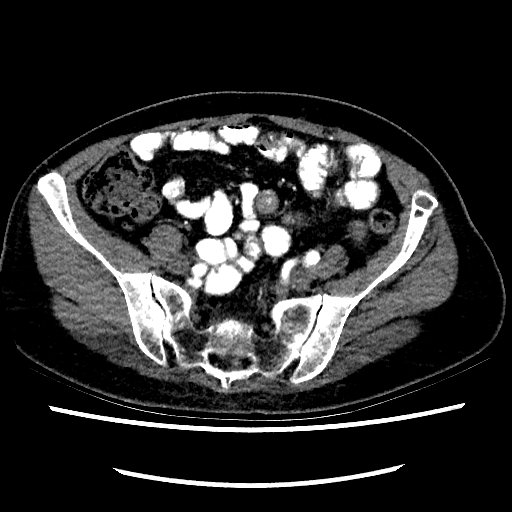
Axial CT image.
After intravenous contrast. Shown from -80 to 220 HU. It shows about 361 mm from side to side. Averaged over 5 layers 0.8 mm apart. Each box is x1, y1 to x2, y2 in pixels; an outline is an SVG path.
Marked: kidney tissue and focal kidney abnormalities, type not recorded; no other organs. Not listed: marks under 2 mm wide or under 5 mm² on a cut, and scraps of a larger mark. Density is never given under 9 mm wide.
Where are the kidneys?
This slice is roughly 5 cm below the level of the kidneys and shows no kidney.
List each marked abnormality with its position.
None.